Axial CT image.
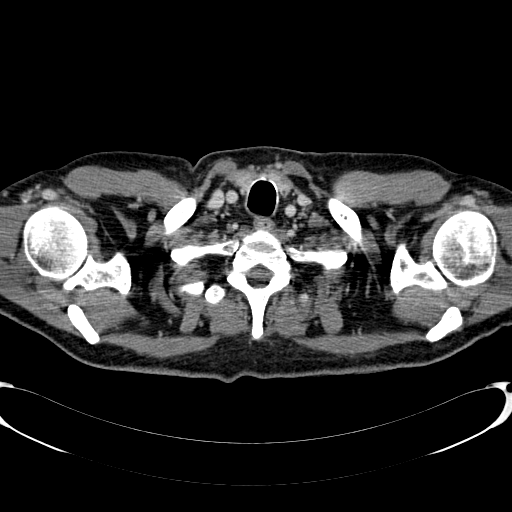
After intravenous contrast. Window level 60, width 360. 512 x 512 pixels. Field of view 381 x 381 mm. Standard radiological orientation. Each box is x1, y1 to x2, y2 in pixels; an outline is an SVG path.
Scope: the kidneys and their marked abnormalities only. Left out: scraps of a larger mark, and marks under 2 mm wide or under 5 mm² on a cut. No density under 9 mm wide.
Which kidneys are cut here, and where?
This slice is about 24 cm above the level of the kidneys and shows no kidney.
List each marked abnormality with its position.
None.